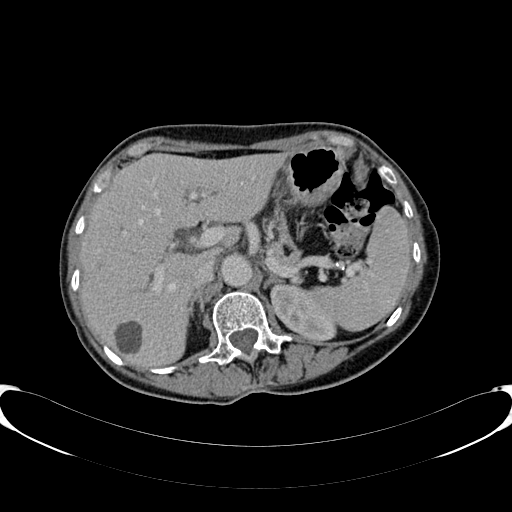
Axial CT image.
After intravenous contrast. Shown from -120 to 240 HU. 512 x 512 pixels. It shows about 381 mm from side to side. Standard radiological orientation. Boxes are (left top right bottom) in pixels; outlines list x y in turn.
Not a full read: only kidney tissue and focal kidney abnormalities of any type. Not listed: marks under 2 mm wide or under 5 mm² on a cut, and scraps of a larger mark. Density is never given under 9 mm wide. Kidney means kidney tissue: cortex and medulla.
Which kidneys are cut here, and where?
This cut lies at the very end of the right kidney. Left kidney (268 282 338 343), at the level of its upper pole.
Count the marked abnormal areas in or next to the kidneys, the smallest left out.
None.
No abnormality is recorded in the left kidney on this cut.